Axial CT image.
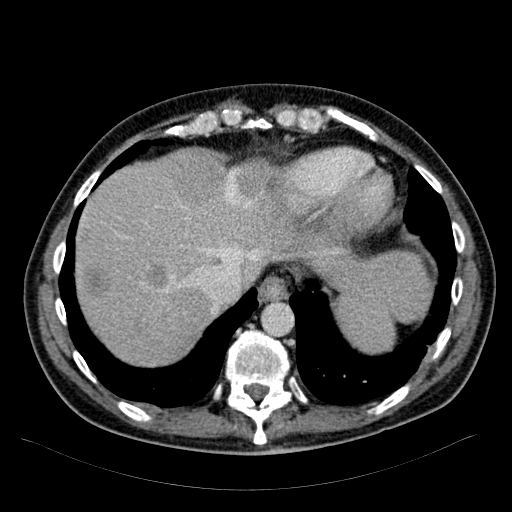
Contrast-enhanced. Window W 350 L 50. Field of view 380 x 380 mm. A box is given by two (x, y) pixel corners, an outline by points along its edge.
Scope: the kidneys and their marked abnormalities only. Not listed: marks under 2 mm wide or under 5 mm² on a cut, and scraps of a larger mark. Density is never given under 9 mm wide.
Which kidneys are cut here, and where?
The slice lies above the level of the kidneys, by roughly 4 cm; no kidney tissue is cut.
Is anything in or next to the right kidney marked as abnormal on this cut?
No.
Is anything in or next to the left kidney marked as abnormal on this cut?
No.